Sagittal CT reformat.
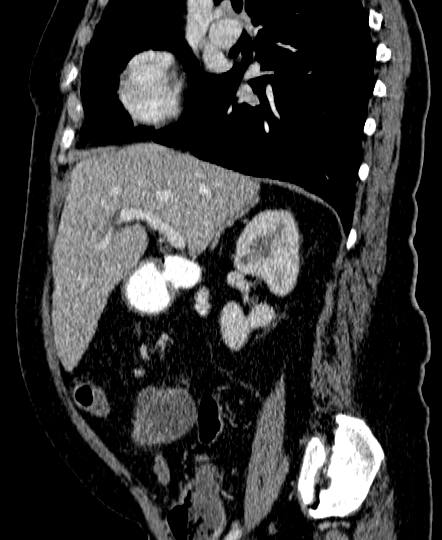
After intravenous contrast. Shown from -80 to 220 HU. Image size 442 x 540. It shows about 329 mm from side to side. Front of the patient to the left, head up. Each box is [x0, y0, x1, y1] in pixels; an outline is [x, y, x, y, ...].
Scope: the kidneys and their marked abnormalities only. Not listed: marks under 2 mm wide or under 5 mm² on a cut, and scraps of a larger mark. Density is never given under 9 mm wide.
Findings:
Right kidney tissue: in two parts, outline [229, 302, 235, 302, 239, 304, 246, 316, 247, 316, 257, 304, 264, 303, 271, 306, 274, 309, 276, 316, 274, 322, 268, 328, 257, 329, 253, 331, 249, 336, 249, 339, 244, 347, 239, 351, 233, 351, 228, 347, 224, 341, 221, 331, 221, 312, 224, 306] and outline [274, 208, 278, 210, 288, 210, 290, 212, 294, 218, 295, 225, 299, 234, 298, 278, 296, 280, 294, 288, 287, 296, 275, 296, 269, 290, 268, 285, 265, 282, 250, 274, 244, 274, 237, 270, 235, 266, 237, 240, 240, 237, 240, 234, 243, 232, 245, 226, 257, 214, 261, 214, 265, 210, 272, 210].
| Finding and side | Description | Size on this cut | Attenuation | Position |
|---|---|---|---|---|
| focal lesion, right kidney | anterior part | 8 by 5 mm | - | [239, 253, 249, 263] |
| focal lesion, right kidney | under 5 mm on this cut | - | - | [262, 213, 271, 221] |